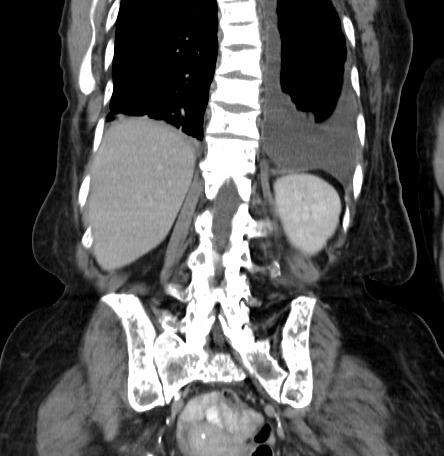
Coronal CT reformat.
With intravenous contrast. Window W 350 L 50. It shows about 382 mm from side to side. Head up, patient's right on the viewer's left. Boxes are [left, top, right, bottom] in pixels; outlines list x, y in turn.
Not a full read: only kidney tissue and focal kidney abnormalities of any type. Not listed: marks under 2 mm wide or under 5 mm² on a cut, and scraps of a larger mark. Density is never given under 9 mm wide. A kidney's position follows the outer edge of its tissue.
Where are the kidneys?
The right kidney is not seen on this cut. Left kidney tissue: outline [287, 174, 312, 174, 320, 176, 336, 190, 340, 197, 341, 213, 335, 234, 330, 237, 327, 240, 326, 245, 313, 256, 308, 256, 301, 251, 295, 249, 288, 241, 288, 238, 282, 226, 282, 222, 275, 202, 274, 182, 280, 176, 284, 176].
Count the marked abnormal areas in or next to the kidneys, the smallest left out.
None.
No focal abnormality is marked in the left kidney on this image.